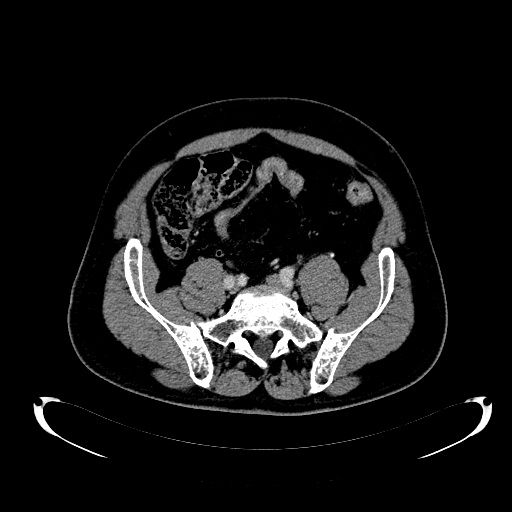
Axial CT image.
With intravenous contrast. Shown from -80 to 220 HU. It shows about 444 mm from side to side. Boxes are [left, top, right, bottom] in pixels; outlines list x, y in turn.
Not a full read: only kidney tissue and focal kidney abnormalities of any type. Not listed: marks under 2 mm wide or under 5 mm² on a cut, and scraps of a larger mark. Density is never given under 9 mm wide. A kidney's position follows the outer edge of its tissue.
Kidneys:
No kidney is on this slice, which lies about 6 cm below the level of the kidneys.